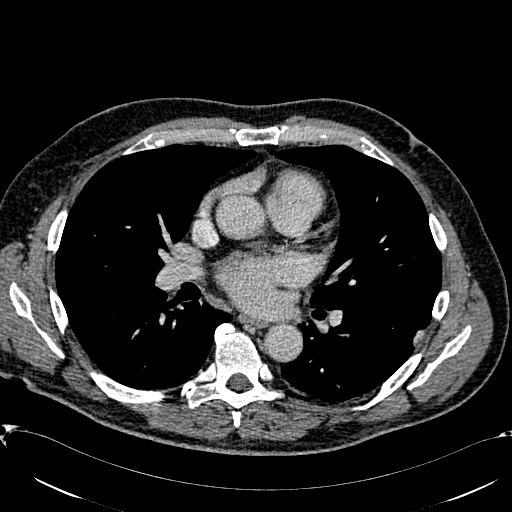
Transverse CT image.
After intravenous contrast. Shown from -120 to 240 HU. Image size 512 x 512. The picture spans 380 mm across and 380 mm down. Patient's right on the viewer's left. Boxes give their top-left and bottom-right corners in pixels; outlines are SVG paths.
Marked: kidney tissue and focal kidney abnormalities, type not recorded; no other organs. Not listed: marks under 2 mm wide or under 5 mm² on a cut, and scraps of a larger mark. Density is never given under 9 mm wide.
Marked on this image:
No kidney is on this slice, which lies roughly 15 cm above the level of the kidney.